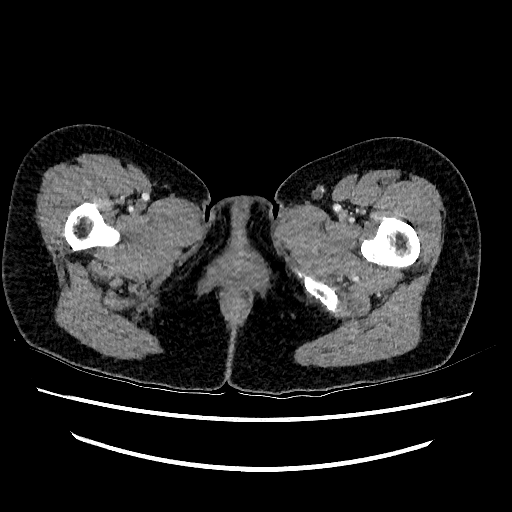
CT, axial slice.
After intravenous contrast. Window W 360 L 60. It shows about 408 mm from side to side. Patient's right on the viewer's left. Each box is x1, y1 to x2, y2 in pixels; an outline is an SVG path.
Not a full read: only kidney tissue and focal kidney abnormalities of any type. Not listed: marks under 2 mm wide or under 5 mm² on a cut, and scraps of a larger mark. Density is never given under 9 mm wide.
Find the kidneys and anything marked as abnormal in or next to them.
No kidney is on this slice, which lies about 26 cm below the level of the kidneys.